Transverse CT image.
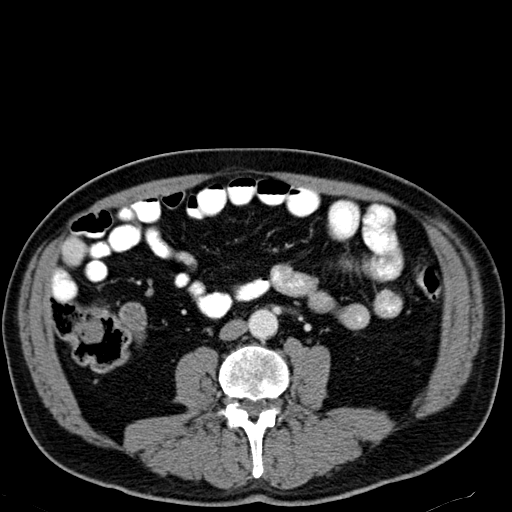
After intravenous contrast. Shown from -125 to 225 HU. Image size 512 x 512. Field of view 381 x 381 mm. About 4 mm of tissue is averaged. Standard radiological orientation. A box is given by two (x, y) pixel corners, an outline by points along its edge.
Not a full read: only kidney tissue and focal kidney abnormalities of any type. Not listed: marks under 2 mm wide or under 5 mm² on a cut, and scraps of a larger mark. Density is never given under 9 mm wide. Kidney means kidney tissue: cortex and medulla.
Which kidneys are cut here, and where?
The slice lies below the level of the kidneys, by less than 3 cm; no kidney tissue is cut.
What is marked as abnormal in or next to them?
None.